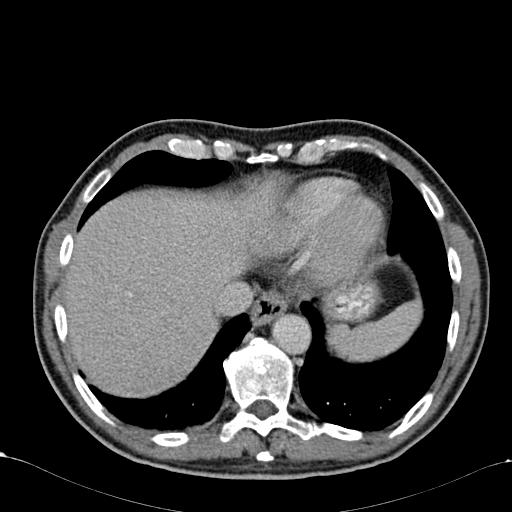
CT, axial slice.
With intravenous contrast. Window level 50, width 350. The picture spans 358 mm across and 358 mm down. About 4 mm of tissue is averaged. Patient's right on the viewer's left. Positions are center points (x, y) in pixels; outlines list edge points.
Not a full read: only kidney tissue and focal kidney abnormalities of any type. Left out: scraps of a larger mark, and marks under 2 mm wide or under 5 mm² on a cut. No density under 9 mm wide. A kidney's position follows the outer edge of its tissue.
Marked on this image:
This slice is roughly 5 cm above the level of the kidney and shows no kidney.